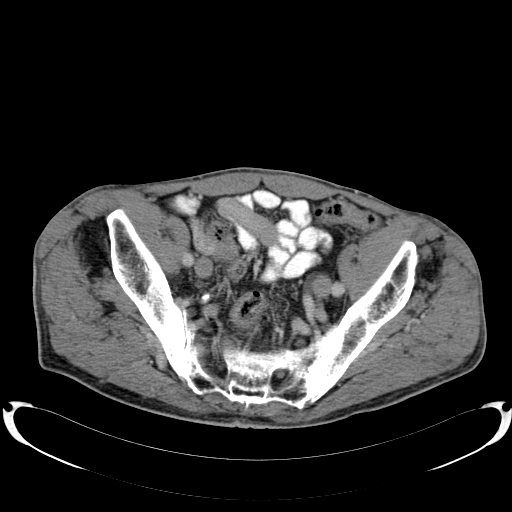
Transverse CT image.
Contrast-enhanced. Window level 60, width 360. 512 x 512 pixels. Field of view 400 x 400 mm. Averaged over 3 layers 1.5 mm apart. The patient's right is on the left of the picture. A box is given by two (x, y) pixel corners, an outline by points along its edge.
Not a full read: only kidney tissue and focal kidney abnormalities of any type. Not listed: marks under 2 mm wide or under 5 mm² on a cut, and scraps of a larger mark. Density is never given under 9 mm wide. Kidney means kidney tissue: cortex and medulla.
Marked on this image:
This slice is about 9 cm below the level of the kidneys and shows no kidney.